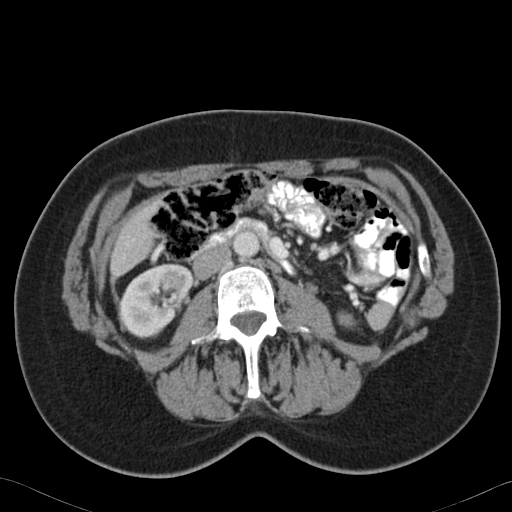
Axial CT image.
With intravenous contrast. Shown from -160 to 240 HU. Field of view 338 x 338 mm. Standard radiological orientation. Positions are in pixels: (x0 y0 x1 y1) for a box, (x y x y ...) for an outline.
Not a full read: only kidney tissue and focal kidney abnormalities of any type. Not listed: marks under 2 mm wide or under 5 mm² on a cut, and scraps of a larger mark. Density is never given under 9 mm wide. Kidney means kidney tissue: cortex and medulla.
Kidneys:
Right kidney tissue: (118 262 195 340). Left kidney tissue: (337 313 355 328).
No focal abnormality is marked in either kidney on this image.